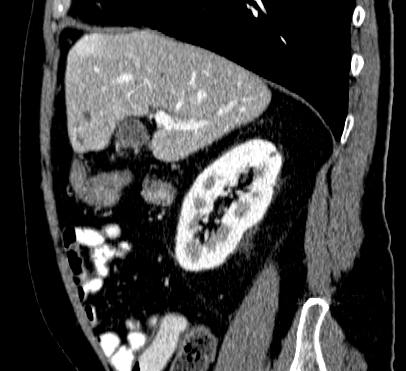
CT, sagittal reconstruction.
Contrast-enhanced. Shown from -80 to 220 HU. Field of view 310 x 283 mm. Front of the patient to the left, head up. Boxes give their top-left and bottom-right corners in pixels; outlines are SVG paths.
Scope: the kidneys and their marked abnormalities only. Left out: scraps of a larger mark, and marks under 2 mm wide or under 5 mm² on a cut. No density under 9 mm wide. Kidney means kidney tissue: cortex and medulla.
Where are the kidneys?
Right kidney tissue: x1=173 y1=135 x2=284 y2=275.
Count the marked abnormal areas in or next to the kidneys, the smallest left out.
One.
- The right kidney has a focal abnormality of 6 x 4 mm, posterior upper pole, at x1=268 y1=150 x2=277 y2=158.